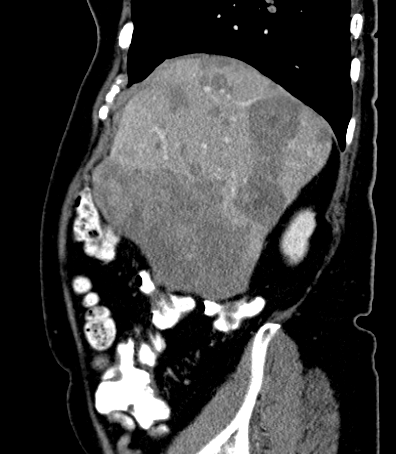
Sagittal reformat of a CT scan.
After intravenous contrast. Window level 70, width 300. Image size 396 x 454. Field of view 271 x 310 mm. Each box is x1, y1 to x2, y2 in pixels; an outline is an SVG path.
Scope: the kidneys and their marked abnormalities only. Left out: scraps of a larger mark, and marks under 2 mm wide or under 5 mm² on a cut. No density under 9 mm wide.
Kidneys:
Right kidney tissue: outline M304 211H311L313 214L315 229L311 237L309 248L299 261H293L280 247L282 242V236L290 225L294 216Z.
No focal abnormality is marked in the right kidney on this image.